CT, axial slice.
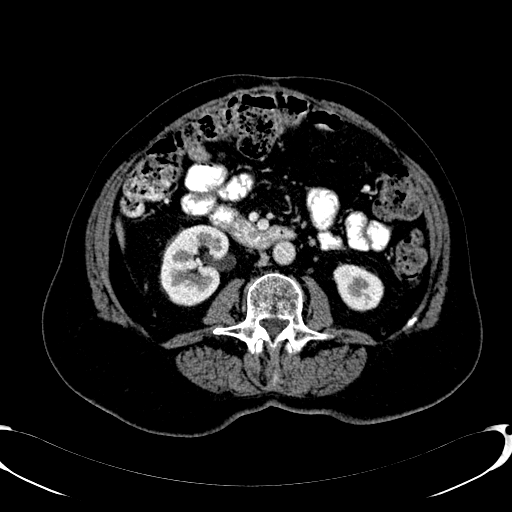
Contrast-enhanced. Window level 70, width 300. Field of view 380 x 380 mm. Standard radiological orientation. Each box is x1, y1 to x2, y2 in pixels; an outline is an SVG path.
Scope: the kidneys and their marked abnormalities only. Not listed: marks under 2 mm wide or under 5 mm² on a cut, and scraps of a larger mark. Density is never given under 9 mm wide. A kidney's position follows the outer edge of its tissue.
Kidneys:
Right kidney tissue: outline M200 225L212 226L213 228L220 230L226 238H228L229 246L225 255L220 260L215 261L210 256L209 249L206 246L204 245L198 249L192 259V264L195 273L198 276L205 269L212 268L216 271L218 275L219 273V284L215 291L205 301L195 306H182L173 302L170 299L161 284L162 263L166 252L174 239L185 230L193 226Z, at the level of its mid portion. Left kidney tissue: outline M342 264L357 265L358 267L364 268L367 271L371 272L372 274L376 275L381 280L384 287V294L379 305L375 309L366 311L350 309L342 300L340 293L338 292L337 284L334 280L335 268L339 267Z, at the level of its lower pole.
No focal lesion is recorded in either kidney on this cut.